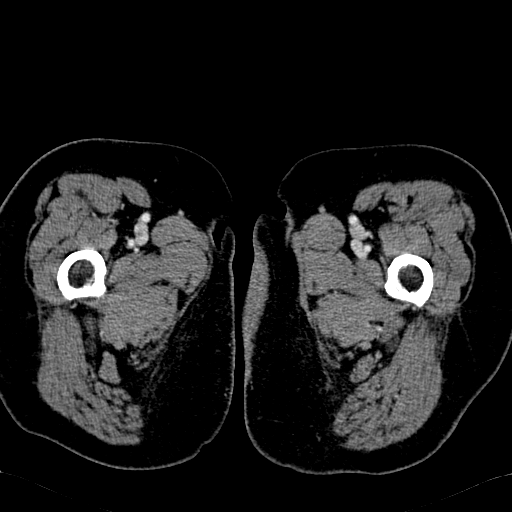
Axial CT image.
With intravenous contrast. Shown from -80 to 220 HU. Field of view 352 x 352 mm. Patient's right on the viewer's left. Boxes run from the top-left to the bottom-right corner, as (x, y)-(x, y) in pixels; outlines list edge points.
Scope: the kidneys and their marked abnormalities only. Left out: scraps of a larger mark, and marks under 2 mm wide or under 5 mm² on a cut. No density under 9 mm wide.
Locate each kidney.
This slice is roughly 24 cm below the level of the kidney and shows no kidney.
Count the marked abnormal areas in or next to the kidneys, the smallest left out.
None.